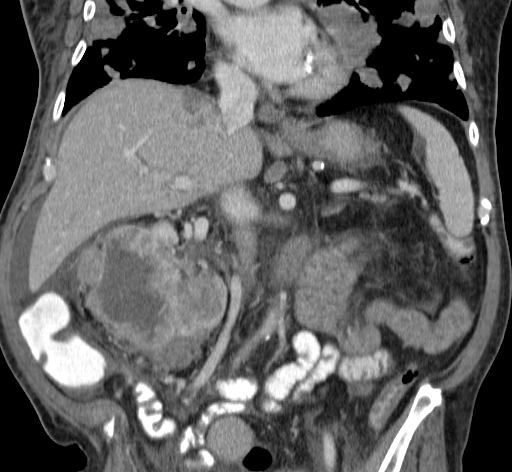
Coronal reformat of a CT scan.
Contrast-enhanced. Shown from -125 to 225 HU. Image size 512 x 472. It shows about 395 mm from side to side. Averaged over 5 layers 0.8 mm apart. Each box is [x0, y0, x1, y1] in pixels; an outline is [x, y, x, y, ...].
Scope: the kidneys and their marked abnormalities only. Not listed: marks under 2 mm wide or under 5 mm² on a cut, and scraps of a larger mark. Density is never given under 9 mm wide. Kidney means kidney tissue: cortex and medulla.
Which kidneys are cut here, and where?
Right kidney tissue: in two parts, outline [163, 220, 168, 220, 170, 222, 174, 227, 177, 234, 178, 242, 173, 249, 181, 255, 197, 263, 199, 265, 198, 268, 185, 268, 184, 269, 178, 268, 184, 262, 179, 261, 174, 257, 172, 255, 170, 249, 163, 249, 150, 235, 146, 233, 146, 226, 149, 227, 154, 226] and [148, 365, 174, 377]. No left kidney on this image.
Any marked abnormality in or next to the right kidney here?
Yes. The right kidney has a lesion of 122 x 102 mm, outline [120, 225, 143, 226, 146, 228, 147, 232, 150, 235, 152, 235, 164, 249, 171, 249, 171, 252, 179, 260, 184, 261, 178, 268, 180, 270, 179, 276, 181, 278, 197, 278, 203, 273, 212, 272, 215, 276, 219, 277, 218, 282, 226, 290, 227, 301, 224, 303, 225, 309, 223, 312, 223, 318, 218, 324, 219, 326, 209, 332, 211, 339, 207, 340, 202, 344, 200, 348, 202, 353, 197, 354, 191, 362, 181, 368, 165, 369, 151, 367, 148, 365, 136, 365, 148, 364, 150, 363, 147, 361, 146, 358, 143, 358, 140, 354, 123, 354, 121, 352, 115, 352, 118, 350, 124, 343, 111, 334, 104, 334, 101, 332, 106, 327, 100, 326, 94, 320, 93, 314, 87, 305, 87, 294, 92, 289, 88, 286, 80, 285, 78, 274, 75, 272, 78, 268, 73, 266, 74, 261, 80, 259, 85, 256, 81, 254, 82, 249, 88, 249, 92, 247, 95, 245, 93, 243, 96, 239, 104, 239, 111, 231]; attenuation near 45 HU, close to the kidney tissue beside it (about 55 HU).
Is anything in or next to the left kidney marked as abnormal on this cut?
No.